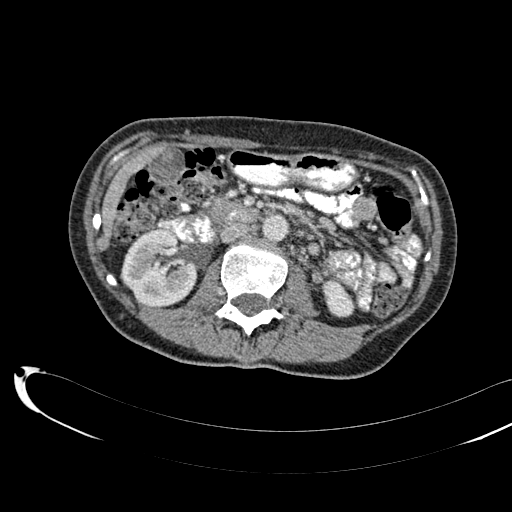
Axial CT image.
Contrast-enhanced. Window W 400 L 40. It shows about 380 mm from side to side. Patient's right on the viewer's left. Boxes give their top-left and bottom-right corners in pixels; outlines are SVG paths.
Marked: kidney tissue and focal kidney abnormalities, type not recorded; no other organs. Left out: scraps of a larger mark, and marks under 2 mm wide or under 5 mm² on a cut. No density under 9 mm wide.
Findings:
The right renal parenchyma is at x1=120 y1=227 x2=199 y2=308; the slice crosses its interpolar region. The left renal parenchyma is at x1=320 y1=278 x2=358 y2=320, cut through its lower pole.
No focal abnormality is marked in either kidney on this image.